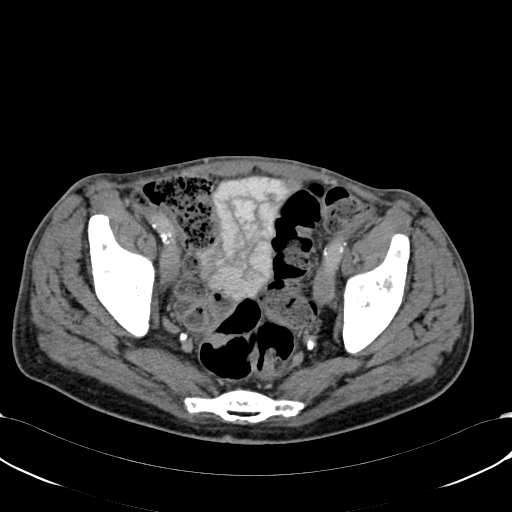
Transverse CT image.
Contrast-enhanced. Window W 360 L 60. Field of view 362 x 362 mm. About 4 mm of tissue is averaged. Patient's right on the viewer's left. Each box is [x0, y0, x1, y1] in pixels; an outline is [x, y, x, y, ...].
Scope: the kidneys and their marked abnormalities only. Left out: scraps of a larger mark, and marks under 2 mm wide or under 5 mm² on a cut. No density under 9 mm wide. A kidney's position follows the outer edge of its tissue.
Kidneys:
The slice lies below the level of the kidneys, by about 12 cm; no kidney tissue is cut.